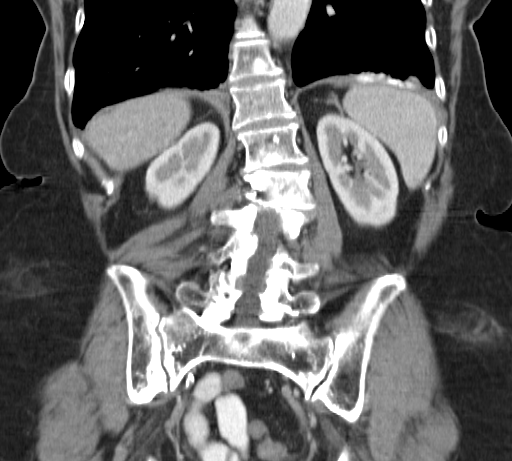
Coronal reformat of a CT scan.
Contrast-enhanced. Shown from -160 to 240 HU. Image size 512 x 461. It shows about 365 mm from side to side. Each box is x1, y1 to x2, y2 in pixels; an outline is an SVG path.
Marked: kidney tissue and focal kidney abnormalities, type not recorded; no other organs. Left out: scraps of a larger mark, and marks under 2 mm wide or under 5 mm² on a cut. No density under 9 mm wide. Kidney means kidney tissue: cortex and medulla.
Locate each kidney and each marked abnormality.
Right kidney tissue: x1=144 y1=120 x2=221 y2=210. Left kidney tissue: x1=315 y1=112 x2=400 y2=228.
No focal abnormality is marked in either kidney on this image.